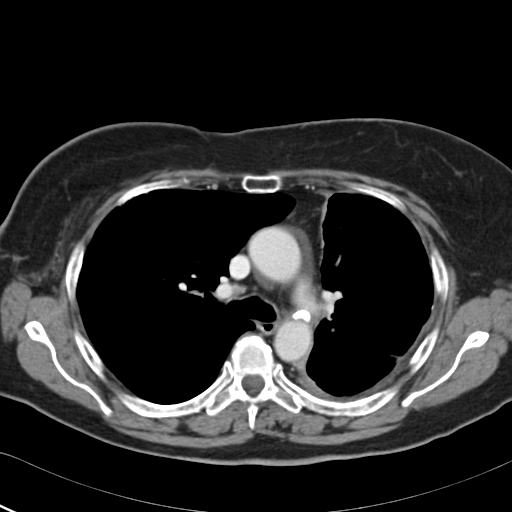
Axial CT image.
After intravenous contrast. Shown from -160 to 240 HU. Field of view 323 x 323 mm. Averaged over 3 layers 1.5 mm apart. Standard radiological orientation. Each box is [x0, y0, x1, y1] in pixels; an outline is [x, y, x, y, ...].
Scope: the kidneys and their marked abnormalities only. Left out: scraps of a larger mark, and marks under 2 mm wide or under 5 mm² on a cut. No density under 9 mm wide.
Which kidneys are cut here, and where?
This slice is about 17 cm above the level of the kidneys and shows no kidney.
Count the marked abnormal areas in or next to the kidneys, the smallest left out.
None.